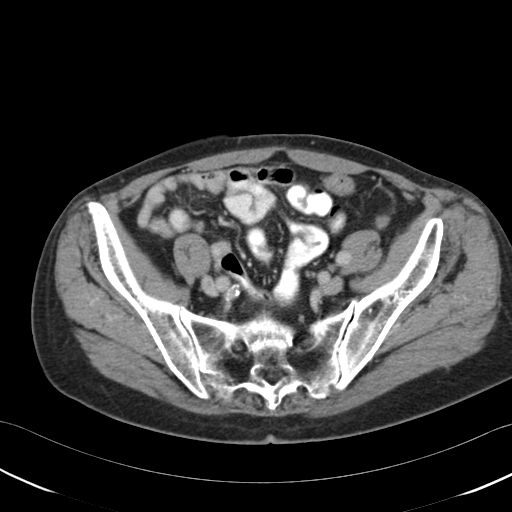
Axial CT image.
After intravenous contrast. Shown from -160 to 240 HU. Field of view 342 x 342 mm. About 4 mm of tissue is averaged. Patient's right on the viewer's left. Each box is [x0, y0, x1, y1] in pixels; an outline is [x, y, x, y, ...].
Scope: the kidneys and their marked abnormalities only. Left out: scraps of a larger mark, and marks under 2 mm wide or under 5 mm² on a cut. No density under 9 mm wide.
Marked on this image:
No kidney is on this slice, which lies roughly 7 cm below the level of the kidneys.